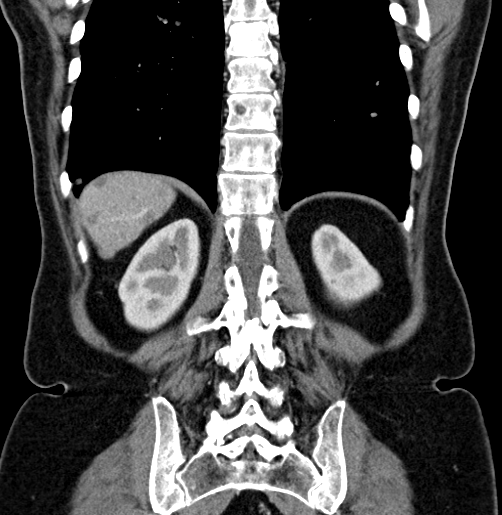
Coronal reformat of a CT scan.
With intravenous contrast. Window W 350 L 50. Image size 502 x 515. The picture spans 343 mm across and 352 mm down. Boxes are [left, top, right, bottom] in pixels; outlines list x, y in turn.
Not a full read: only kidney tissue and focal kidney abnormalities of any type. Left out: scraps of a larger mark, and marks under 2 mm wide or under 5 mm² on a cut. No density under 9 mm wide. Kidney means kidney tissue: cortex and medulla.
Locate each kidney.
The right renal parenchyma is at [116, 216, 202, 332]. Left kidney tissue: [309, 222, 382, 304].
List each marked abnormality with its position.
No focal lesion is recorded in either kidney on this cut.